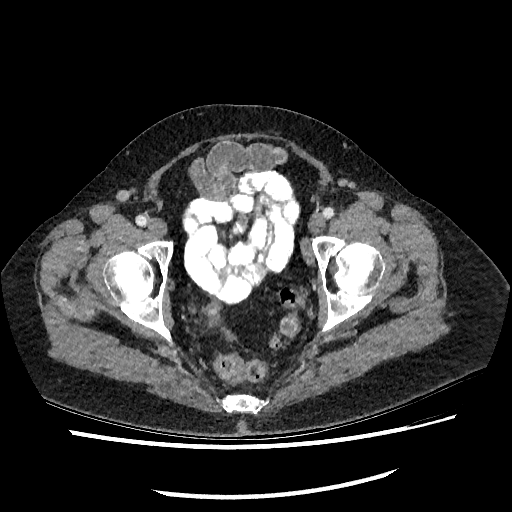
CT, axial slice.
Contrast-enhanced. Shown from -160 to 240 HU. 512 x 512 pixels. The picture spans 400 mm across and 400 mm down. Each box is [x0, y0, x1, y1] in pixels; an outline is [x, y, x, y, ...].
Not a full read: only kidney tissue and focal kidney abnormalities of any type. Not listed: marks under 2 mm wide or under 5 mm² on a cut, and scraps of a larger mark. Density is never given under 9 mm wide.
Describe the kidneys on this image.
The slice lies below the level of the kidneys, by about 13 cm; no kidney tissue is cut.